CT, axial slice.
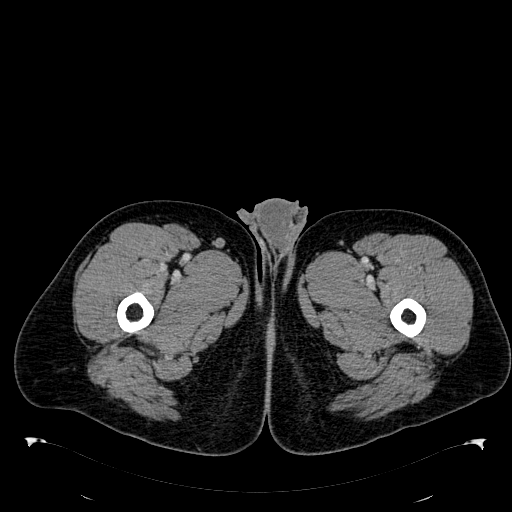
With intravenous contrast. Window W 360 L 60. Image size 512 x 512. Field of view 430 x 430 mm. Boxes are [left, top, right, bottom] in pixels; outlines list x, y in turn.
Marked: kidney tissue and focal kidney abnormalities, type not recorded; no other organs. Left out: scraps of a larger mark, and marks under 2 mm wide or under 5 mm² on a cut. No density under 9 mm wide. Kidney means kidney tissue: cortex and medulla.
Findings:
The slice lies below the level of the kidneys, by about 31 cm; no kidney tissue is cut.